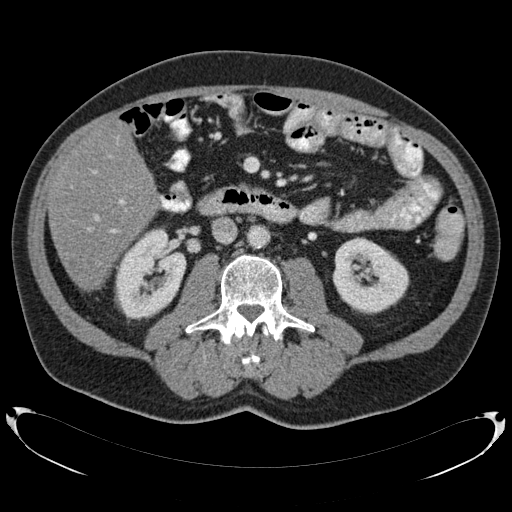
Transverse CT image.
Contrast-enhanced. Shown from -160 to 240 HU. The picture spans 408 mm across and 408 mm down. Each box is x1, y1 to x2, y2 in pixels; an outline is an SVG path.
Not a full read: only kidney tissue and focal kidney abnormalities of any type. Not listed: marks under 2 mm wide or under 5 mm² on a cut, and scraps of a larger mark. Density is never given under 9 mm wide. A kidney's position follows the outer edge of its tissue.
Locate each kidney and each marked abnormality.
Right kidney x1=115 y1=228 x2=188 y2=319. Left kidney x1=331 y1=236 x2=410 y2=314.
No focal abnormality is marked in either kidney on this image.